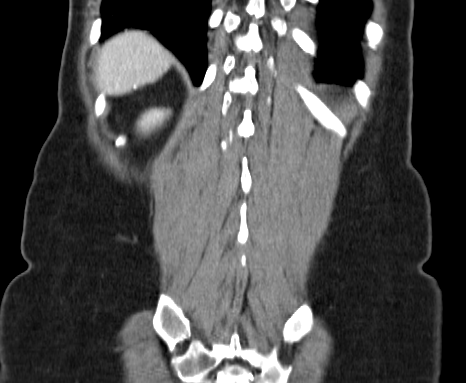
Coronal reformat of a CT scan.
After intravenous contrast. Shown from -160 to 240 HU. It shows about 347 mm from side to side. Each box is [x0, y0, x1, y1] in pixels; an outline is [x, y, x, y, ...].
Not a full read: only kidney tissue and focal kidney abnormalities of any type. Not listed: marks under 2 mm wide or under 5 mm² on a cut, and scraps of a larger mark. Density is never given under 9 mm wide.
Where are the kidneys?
Right kidney [137, 107, 170, 133]. No left kidney on this image.
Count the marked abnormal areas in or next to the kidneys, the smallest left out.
None.
No focal abnormality is marked in the right kidney on this image.